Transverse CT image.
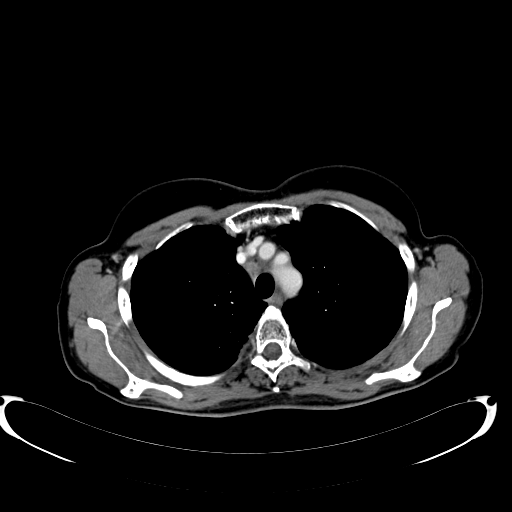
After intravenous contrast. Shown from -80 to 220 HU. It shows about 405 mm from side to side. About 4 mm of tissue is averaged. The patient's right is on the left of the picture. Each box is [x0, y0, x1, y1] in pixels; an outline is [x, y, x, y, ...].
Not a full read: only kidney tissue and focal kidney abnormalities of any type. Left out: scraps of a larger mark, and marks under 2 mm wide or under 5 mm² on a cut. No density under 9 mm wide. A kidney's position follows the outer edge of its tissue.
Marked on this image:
The slice lies above the level of the kidney, by about 21 cm; no kidney tissue is cut.